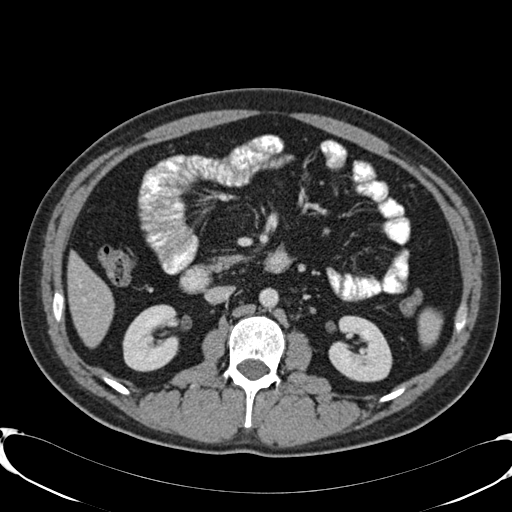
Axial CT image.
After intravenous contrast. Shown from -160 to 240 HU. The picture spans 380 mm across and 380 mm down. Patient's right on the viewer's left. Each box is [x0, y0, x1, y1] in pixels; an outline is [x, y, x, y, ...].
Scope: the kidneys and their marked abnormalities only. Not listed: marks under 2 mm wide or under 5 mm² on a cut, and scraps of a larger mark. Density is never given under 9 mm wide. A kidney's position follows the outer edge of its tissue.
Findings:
The right renal parenchyma is at [121, 303, 182, 372]. Left kidney tissue: [328, 314, 394, 384].
No focal abnormality is marked in either kidney on this image.